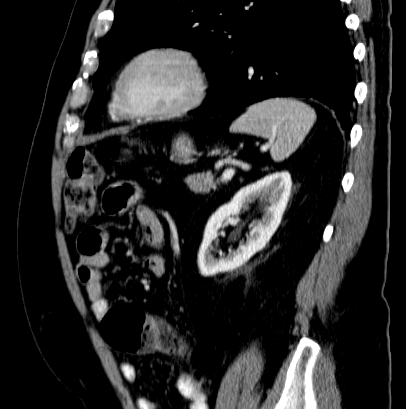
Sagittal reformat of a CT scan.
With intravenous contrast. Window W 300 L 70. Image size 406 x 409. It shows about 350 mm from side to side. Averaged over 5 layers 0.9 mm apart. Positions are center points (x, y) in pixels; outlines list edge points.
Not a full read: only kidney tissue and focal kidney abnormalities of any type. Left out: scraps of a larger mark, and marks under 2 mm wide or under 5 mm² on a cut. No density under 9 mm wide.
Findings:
Left kidney tissue: outline (284, 170) (288, 171) (290, 174) (292, 182) (291, 195) (287, 207) (283, 213) (280, 225) (264, 249) (256, 253) (243, 266) (236, 270) (219, 273) (214, 276) (202, 276) (197, 265) (197, 255) (203, 238) (203, 232) (210, 216) (219, 207) (227, 203) (238, 190) (244, 186) (253, 183) (272, 172).